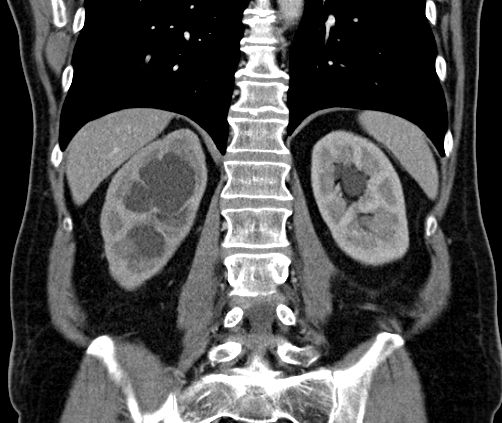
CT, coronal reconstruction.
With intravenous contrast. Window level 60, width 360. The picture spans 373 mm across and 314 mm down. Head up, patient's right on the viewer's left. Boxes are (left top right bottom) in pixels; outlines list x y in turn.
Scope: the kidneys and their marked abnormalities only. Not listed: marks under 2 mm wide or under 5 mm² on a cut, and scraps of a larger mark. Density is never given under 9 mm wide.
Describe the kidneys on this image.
Right kidney (98 127 209 290). Left kidney (310 129 411 267).
No focal abnormality is marked in either kidney on this image.